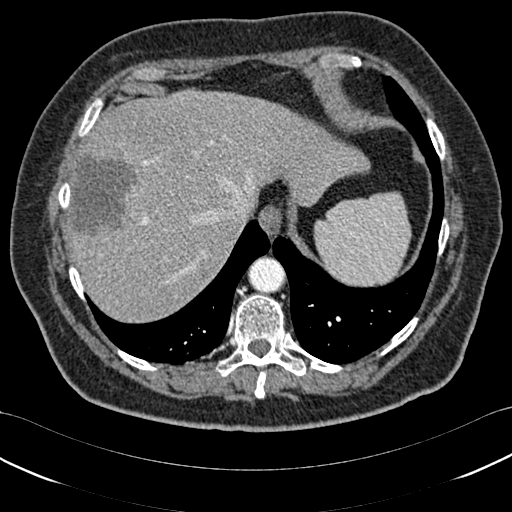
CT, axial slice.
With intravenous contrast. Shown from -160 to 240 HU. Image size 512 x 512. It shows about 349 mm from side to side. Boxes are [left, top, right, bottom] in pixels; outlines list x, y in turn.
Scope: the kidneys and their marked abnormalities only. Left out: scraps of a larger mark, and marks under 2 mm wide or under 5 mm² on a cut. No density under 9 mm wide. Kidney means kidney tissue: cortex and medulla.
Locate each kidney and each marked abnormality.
The slice lies above the level of the kidneys, by roughly 3 cm; no kidney tissue is cut.